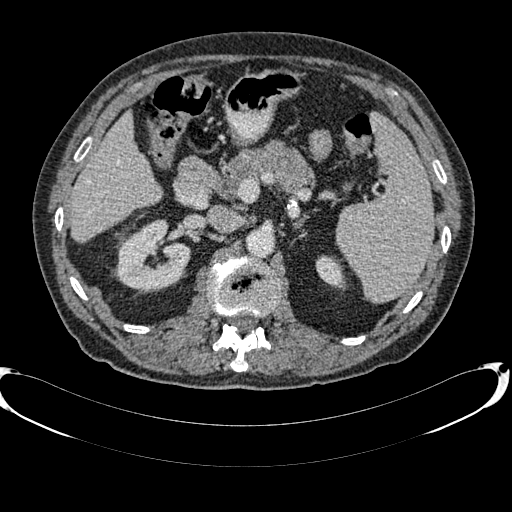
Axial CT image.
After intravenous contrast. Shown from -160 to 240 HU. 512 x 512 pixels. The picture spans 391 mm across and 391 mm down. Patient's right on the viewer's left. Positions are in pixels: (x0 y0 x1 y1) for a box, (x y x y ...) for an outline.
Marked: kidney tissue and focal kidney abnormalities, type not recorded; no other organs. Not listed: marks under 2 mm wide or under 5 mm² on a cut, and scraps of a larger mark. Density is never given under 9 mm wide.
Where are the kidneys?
The right renal parenchyma is at (115 218 192 293). Left kidney (314 253 348 291), cut through its upper pole.
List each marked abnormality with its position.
No focal abnormality is marked in either kidney on this image.